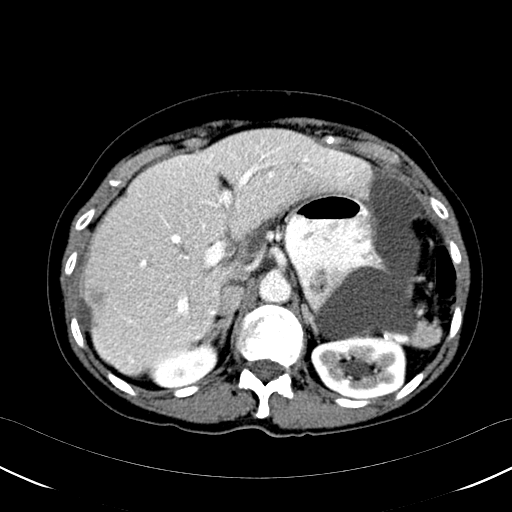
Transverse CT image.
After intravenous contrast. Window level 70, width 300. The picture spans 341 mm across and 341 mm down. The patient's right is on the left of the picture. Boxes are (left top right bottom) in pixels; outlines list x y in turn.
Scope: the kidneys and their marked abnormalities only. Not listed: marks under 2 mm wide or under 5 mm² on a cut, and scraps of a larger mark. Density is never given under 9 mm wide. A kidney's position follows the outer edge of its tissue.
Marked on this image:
Right kidney tissue: (151 345 218 390), at the level of its upper pole. Left kidney (309 335 406 401).
No focal abnormality is marked in either kidney on this image.